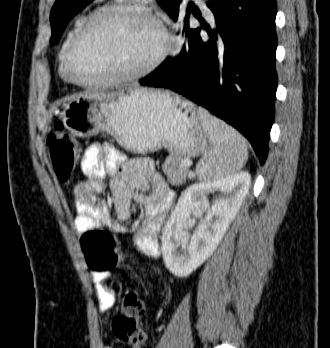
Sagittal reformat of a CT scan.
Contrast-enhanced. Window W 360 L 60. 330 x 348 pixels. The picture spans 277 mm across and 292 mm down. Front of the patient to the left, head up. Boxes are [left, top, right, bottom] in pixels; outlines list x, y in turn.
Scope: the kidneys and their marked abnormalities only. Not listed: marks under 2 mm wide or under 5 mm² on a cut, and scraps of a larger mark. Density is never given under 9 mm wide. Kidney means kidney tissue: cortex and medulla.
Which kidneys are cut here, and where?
Left kidney tissue: outline [242, 171, 248, 172, 248, 174, 251, 177, 249, 193, 239, 209, 236, 217, 233, 219, 224, 239, 220, 242, 213, 254, 187, 277, 176, 277, 170, 273, 163, 261, 163, 256, 161, 252, 162, 236, 169, 218, 172, 215, 176, 204, 183, 193, 189, 186, 192, 186, 198, 182, 209, 182, 211, 180, 226, 179, 229, 175, 235, 175].
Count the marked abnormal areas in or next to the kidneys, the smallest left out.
None.
No focal lesion is recorded in the left kidney on this cut.